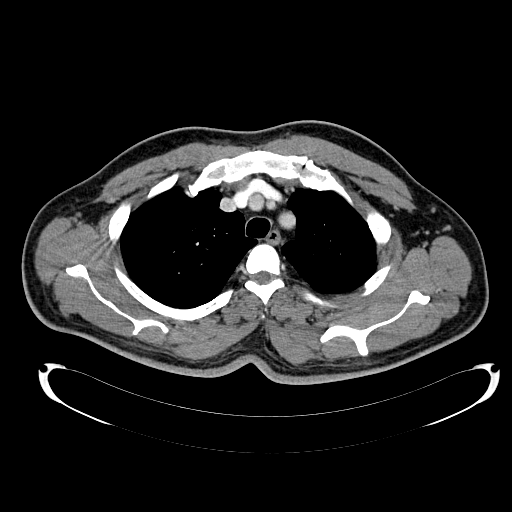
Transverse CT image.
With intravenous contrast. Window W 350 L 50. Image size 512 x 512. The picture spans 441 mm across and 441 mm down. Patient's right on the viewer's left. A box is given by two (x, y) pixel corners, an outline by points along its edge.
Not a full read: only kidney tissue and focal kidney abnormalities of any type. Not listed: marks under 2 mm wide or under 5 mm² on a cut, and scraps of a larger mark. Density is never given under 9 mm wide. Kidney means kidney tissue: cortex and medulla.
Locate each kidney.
The slice lies above the level of the kidneys, by about 20 cm; no kidney tissue is cut.
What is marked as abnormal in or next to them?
None.